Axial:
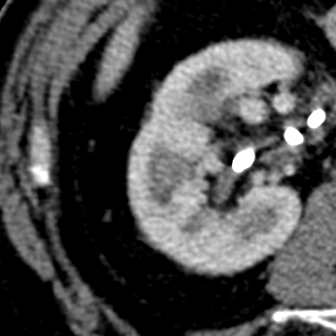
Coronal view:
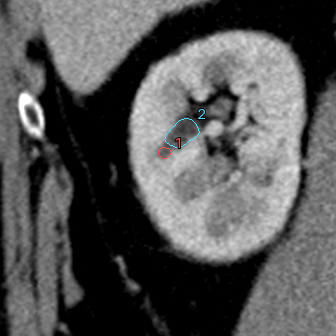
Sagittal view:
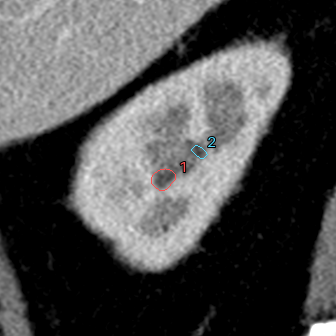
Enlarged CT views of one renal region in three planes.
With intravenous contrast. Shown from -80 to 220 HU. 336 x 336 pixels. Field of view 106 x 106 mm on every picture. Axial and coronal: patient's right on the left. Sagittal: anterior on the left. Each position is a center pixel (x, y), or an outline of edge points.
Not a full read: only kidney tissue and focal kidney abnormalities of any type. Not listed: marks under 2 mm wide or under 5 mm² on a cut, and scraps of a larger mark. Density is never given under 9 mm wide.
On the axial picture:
Right kidney tissue: outline (241, 40) (262, 40) (281, 44) (294, 52) (294, 56) (298, 59) (298, 67) (288, 77) (276, 79) (268, 83) (254, 96) (242, 99) (231, 105) (221, 121) (210, 129) (209, 145) (211, 163) (206, 175) (207, 196) (213, 204) (233, 207) (250, 190) (260, 185) (274, 182) (276, 185) (289, 187) (298, 196) (301, 213) (298, 223) (294, 226) (291, 233) (278, 248) (267, 254) (264, 258) (247, 268) (229, 273) (201, 272) (184, 267) (181, 262) (175, 260) (169, 254) (158, 250) (148, 240) (143, 231) (143, 227) (140, 225) (127, 199) (127, 163) (139, 131) (147, 119) (149, 108) (153, 104) (156, 90) (162, 85) (168, 74) (178, 64) (192, 58) (196, 54) (208, 50) (213, 45), cut through its middle third.
Right renal lesion, at center (164, 201); only its edge is cut here.
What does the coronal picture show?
Right kidney tissue: outline (229, 30) (262, 33) (285, 43) (288, 45) (299, 65) (305, 89) (305, 107) (299, 138) (298, 184) (294, 191) (287, 216) (279, 231) (269, 243) (233, 261) (203, 261) (176, 248) (157, 226) (145, 204) (130, 158) (129, 123) (138, 90) (143, 84) (148, 72) (158, 62) (178, 51) (186, 44).
1. Right renal lesion, under 5 mm on this cut.
2. Lesion of the right kidney, lateral part, 10 x 8 mm.
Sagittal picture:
Right kidney tissue: outline (243, 43) (274, 43) (285, 53) (289, 65) (287, 88) (277, 109) (270, 118) (268, 126) (261, 135) (244, 173) (234, 189) (221, 204) (214, 219) (208, 224) (194, 247) (187, 253) (174, 262) (157, 268) (141, 267) (128, 262) (109, 240) (93, 229) (79, 215) (73, 203) (73, 186) (76, 181) (83, 148) (89, 138) (116, 110) (143, 89) (220, 50).
1. 7 x 6 mm lesion of the right kidney, middle third.
2. Right renal lesion, smaller than 5 mm in this plane.
Axial center (164, 201), coronal center (165, 153) and sagittal center (199, 152) show the same lesion: right kidney, posterolateral middle third.